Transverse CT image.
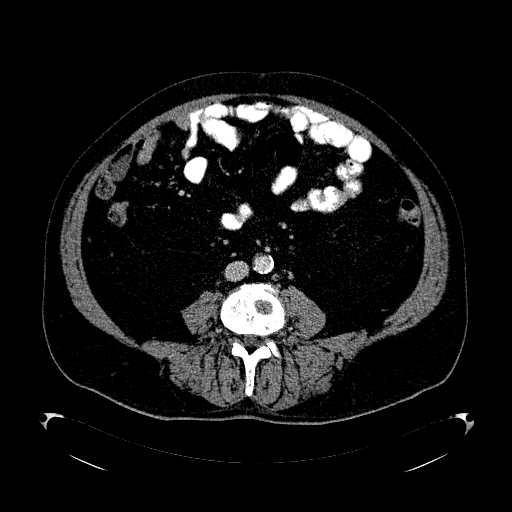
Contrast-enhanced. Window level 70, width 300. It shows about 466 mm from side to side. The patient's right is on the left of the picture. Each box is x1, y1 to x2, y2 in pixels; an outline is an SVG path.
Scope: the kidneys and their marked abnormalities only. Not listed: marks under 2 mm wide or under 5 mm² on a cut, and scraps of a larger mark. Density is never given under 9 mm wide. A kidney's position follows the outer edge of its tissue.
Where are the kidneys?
The slice lies below the level of the kidneys, by roughly 3 cm; no kidney tissue is cut.
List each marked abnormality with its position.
None.